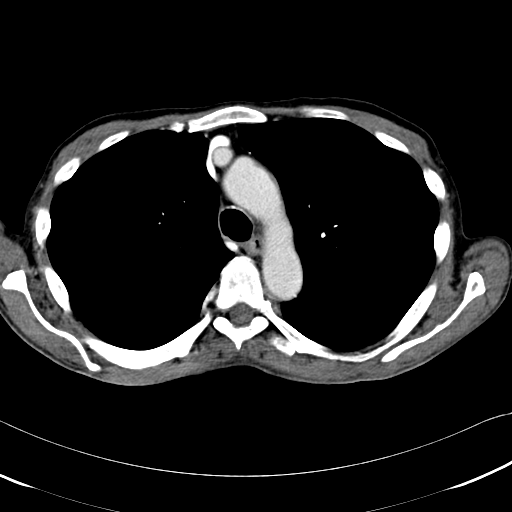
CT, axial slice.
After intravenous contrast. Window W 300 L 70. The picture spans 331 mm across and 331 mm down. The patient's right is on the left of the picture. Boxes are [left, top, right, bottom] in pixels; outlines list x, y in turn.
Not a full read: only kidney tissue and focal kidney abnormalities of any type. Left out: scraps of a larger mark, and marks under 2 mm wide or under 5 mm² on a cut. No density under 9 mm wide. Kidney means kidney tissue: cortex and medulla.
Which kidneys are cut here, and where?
No kidney is on this slice, which lies roughly 16 cm above the level of the kidneys.
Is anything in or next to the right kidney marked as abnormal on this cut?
No.
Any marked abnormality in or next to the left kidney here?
No.